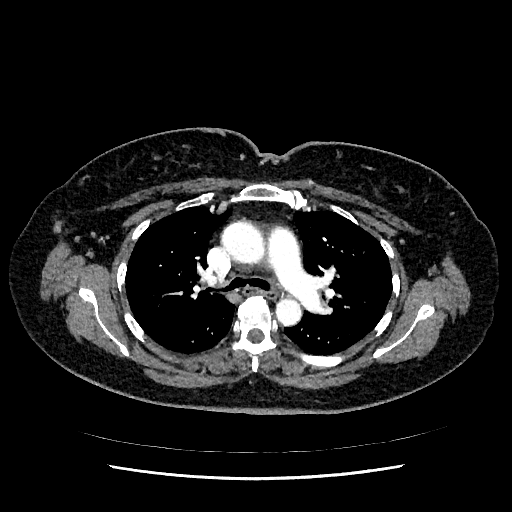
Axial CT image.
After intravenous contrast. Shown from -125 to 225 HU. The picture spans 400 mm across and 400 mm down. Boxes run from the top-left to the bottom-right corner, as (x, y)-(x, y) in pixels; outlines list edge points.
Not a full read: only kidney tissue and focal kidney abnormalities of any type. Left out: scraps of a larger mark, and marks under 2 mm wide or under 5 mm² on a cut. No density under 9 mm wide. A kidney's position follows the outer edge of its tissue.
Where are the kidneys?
This slice is roughly 15 cm above the level of the kidneys and shows no kidney.
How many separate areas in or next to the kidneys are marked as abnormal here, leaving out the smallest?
None.